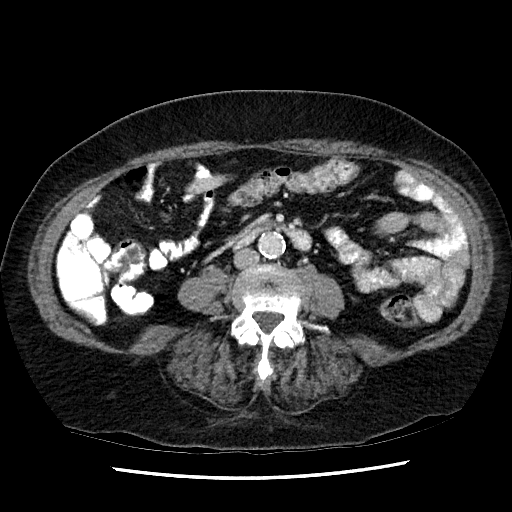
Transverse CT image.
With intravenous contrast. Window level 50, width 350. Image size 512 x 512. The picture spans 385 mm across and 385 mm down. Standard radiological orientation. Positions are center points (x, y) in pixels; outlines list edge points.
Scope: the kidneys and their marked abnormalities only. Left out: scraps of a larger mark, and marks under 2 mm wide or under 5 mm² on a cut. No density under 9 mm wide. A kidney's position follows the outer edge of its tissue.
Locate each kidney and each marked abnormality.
The slice lies below the level of the kidneys, by less than 3 cm; no kidney tissue is cut.